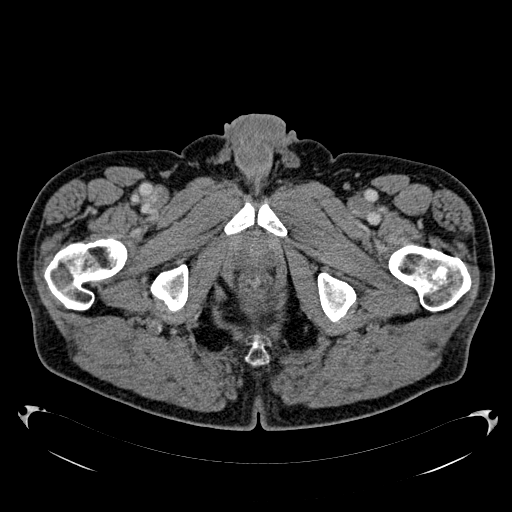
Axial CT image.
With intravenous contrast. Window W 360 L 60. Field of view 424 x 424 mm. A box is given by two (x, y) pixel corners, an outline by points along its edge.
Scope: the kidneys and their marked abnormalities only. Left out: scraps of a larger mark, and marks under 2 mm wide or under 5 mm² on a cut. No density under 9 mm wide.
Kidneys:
The slice lies below the level of the kidney, by about 21 cm; no kidney tissue is cut.